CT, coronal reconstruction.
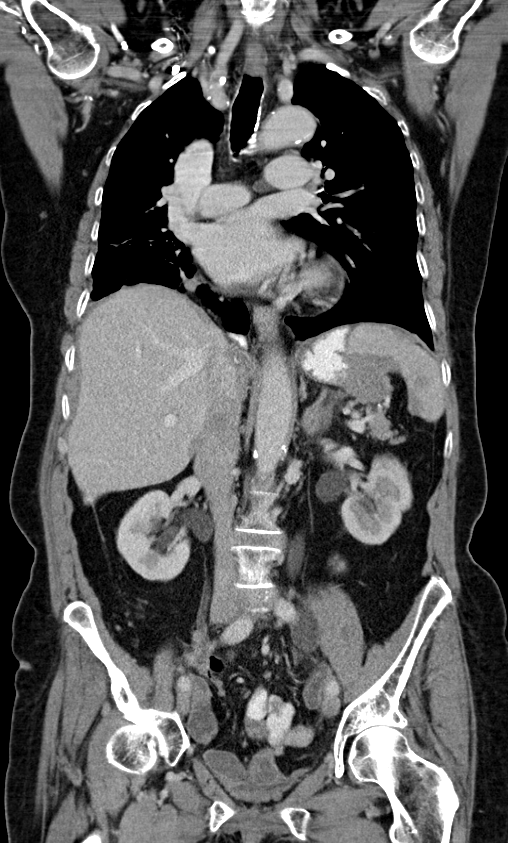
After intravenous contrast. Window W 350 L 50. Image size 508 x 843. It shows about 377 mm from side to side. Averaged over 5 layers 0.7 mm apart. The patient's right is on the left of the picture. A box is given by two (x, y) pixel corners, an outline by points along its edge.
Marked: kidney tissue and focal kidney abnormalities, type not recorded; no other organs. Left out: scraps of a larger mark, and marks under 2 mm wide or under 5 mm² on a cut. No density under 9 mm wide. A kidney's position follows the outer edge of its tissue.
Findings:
Right kidney tissue: outline (155, 490) (164, 491) (168, 495) (170, 501) (170, 512) (161, 523) (151, 528) (150, 548) (160, 553) (163, 553) (182, 542) (187, 542) (189, 547) (188, 558) (181, 573) (167, 580) (149, 580) (143, 578) (131, 567) (117, 548) (117, 532) (127, 513) (144, 495) (150, 491). Left kidney tissue: outline (382, 456) (392, 457) (400, 463) (407, 471) (409, 485) (412, 493) (412, 503) (402, 510) (402, 518) (395, 531) (387, 540) (380, 544) (365, 543) (354, 536) (345, 526) (345, 523) (342, 518) (342, 506) (344, 504) (344, 501) (350, 496) (362, 495) (364, 493) (363, 485) (365, 484) (370, 474) (373, 461) (374, 459).
No focal abnormality is marked in either kidney on this image.